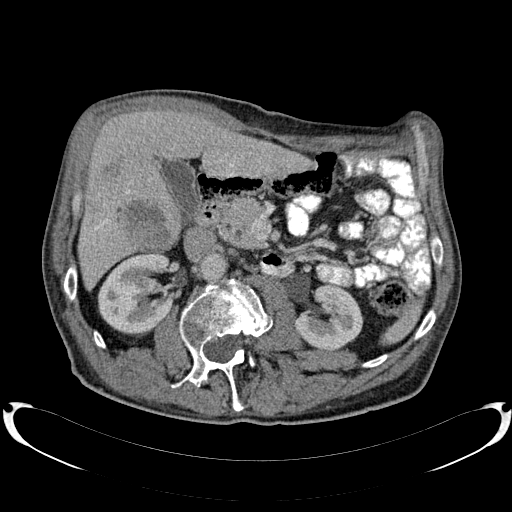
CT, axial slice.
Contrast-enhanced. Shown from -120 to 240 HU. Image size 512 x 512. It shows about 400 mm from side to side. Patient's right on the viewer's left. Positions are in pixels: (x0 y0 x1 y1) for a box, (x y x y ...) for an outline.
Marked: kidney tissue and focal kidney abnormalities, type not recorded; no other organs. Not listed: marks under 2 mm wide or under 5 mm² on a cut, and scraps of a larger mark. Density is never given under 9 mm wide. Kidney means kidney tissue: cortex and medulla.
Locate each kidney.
The right renal parenchyma is at (97 253 175 336), at the level of its middle third. The left renal parenchyma is at (294 282 365 351).
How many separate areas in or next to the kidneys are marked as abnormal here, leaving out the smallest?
None.
No focal abnormality is recorded in either kidney on this cut.